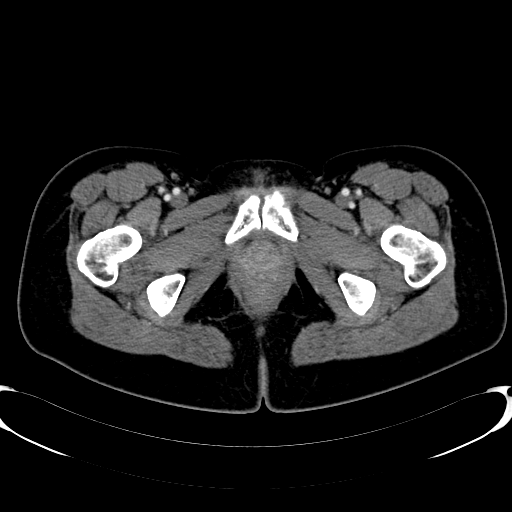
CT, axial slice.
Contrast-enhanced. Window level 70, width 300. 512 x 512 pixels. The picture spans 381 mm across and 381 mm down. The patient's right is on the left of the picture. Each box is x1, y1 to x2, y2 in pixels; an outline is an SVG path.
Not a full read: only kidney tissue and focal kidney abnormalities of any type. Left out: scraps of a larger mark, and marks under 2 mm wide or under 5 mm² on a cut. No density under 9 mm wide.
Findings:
This slice is about 18 cm below the level of the kidneys and shows no kidney.